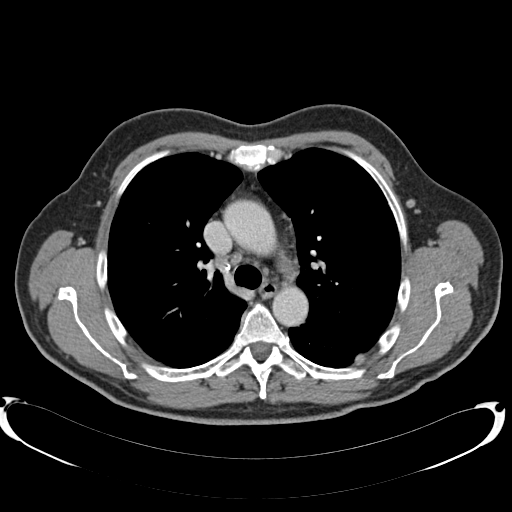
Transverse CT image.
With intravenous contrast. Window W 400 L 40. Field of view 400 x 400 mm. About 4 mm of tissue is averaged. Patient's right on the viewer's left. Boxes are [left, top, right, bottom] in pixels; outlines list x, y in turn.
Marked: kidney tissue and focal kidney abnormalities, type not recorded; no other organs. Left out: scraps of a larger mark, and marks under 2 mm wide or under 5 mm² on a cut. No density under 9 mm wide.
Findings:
This slice is about 16 cm above the level of the kidneys and shows no kidney.